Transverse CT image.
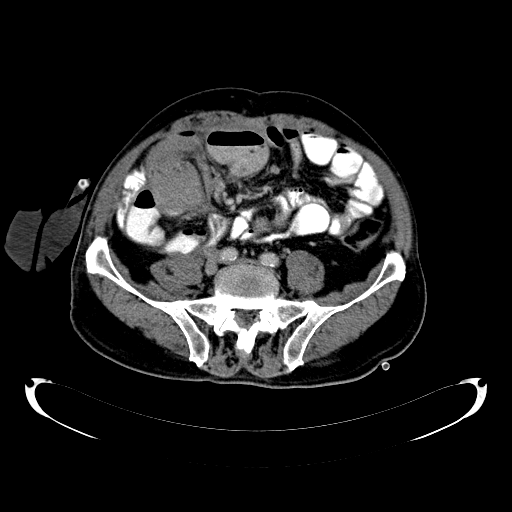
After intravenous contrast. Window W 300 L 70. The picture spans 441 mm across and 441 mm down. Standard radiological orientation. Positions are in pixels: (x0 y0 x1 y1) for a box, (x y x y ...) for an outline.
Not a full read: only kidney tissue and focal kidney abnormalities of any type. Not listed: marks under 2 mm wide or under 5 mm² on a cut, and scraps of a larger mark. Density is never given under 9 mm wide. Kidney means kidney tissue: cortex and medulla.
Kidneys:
The slice lies below the level of the kidneys, by less than 3 cm; no kidney tissue is cut.